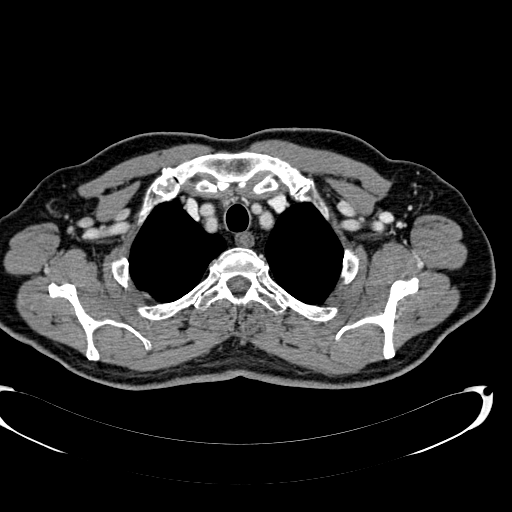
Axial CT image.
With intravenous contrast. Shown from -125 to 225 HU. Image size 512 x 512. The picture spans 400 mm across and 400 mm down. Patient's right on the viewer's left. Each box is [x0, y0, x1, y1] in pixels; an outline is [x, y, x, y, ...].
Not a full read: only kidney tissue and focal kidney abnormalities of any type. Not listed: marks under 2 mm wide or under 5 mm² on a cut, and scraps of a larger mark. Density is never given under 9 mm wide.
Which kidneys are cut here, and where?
No kidney is on this slice, which lies roughly 27 cm above the level of the kidney.
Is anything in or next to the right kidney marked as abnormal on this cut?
No.
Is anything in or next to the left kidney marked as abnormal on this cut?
No.